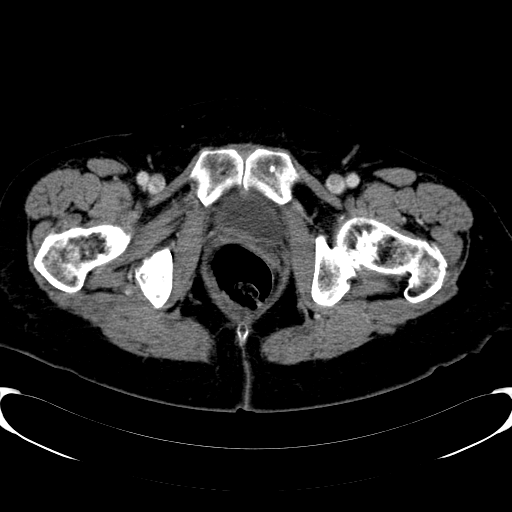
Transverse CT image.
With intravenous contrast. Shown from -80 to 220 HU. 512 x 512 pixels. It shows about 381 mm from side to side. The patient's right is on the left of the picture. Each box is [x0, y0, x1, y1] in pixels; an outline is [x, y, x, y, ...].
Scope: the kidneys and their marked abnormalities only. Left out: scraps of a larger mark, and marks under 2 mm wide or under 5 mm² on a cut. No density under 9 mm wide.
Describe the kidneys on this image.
This slice is roughly 15 cm below the level of the kidneys and shows no kidney.